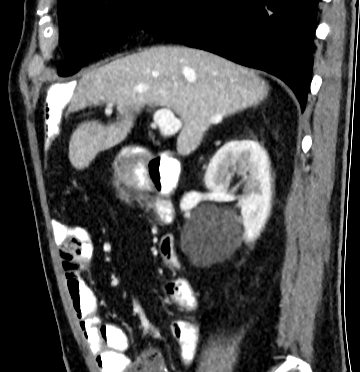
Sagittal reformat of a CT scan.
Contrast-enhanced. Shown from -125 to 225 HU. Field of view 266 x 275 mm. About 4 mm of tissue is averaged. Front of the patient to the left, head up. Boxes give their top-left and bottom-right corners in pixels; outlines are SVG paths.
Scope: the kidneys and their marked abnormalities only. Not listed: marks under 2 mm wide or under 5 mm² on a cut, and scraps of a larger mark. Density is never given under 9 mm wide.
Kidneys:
The right renal parenchyma is at x1=203 y1=137 x2=274 y2=242.